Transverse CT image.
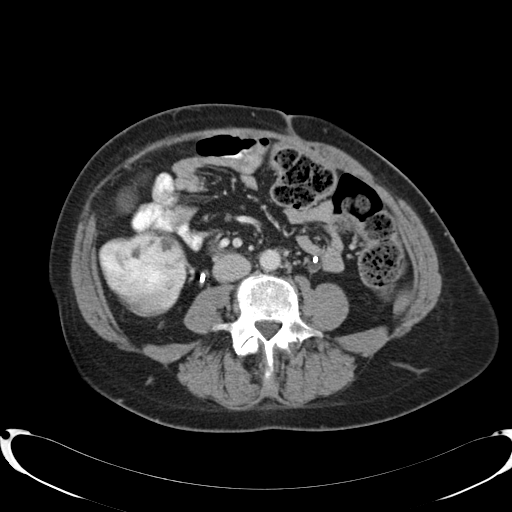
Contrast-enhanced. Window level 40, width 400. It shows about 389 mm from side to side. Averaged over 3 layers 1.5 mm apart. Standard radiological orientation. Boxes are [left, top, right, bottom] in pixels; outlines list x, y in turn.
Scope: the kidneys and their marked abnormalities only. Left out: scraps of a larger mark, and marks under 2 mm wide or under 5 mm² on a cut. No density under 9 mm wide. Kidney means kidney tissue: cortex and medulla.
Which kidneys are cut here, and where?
The slice lies below the level of the kidneys, by less than 3 cm; no kidney tissue is cut.
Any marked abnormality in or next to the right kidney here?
No.
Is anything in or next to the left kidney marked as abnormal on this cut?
No.